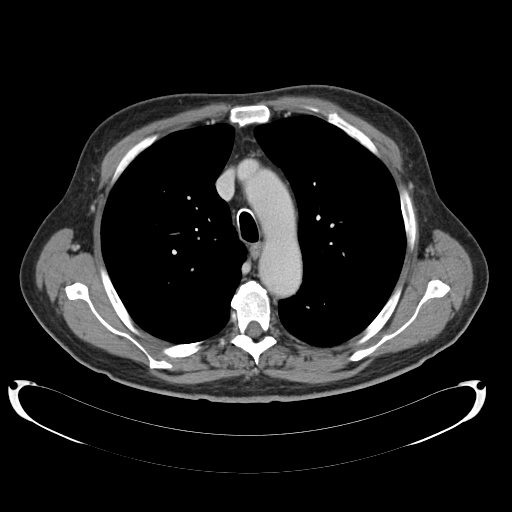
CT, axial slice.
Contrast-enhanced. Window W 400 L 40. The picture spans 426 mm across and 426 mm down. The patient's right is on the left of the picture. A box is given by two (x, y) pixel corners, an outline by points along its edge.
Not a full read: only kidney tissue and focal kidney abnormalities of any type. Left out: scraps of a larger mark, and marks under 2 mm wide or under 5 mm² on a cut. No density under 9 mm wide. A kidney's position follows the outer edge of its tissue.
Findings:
This slice is about 19 cm above the level of the kidneys and shows no kidney.